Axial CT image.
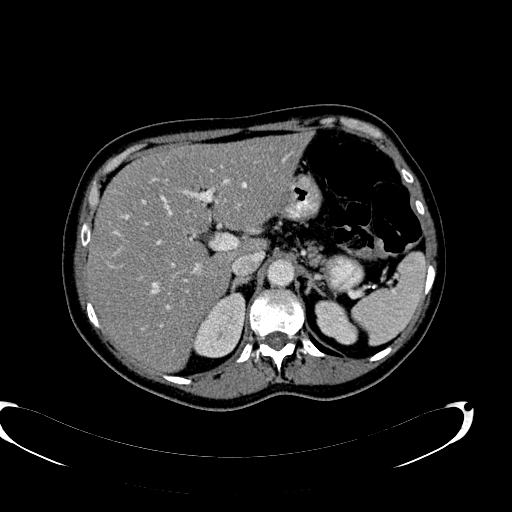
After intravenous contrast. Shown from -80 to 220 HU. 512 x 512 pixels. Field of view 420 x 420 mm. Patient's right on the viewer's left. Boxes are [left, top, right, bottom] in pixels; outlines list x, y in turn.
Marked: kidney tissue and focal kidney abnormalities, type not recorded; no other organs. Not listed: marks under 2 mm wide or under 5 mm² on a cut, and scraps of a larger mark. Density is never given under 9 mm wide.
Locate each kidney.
Right kidney [193, 292, 247, 359]; the slice crosses its upper pole. Left kidney [314, 299, 359, 346]; the slice crosses its upper pole.
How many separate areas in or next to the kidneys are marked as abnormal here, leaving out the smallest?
None.
No focal abnormality is marked in either kidney on this image.